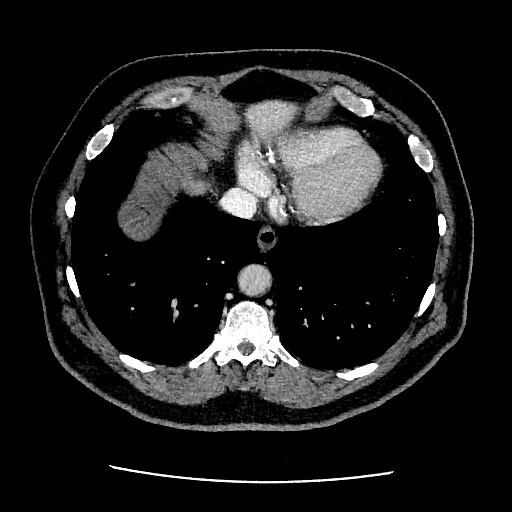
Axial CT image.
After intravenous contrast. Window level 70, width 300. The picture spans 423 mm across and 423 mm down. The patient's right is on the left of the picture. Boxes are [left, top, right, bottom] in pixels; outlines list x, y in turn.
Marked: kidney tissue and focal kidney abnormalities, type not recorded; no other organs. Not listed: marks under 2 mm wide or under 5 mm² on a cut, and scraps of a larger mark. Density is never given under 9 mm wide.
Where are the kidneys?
This slice is roughly 6 cm above the level of the kidneys and shows no kidney.
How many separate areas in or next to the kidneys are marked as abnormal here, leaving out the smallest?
None.